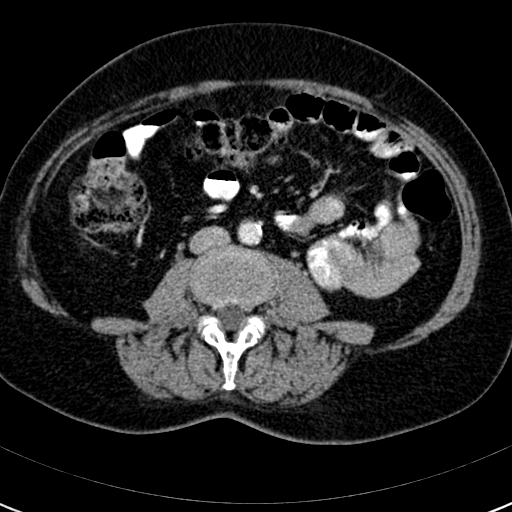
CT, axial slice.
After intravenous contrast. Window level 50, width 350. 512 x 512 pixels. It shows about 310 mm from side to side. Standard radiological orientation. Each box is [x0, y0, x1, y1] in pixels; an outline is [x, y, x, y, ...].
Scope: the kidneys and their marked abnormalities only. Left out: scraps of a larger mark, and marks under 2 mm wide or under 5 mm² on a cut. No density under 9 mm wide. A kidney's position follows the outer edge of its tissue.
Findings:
No kidney is on this slice, which lies less than 3 cm below the level of the kidneys.